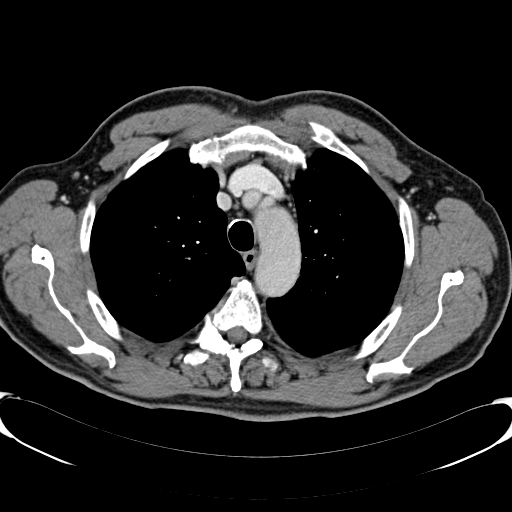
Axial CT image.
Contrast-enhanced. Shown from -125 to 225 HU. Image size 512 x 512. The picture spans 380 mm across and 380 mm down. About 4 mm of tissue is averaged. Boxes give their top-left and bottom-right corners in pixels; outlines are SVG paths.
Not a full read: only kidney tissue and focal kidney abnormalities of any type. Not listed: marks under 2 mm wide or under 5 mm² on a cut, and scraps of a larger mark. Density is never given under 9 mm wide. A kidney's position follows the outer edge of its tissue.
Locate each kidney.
The slice lies above the level of the kidneys, by roughly 22 cm; no kidney tissue is cut.
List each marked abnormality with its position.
None.